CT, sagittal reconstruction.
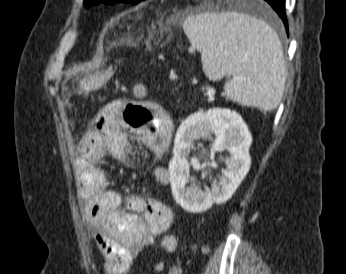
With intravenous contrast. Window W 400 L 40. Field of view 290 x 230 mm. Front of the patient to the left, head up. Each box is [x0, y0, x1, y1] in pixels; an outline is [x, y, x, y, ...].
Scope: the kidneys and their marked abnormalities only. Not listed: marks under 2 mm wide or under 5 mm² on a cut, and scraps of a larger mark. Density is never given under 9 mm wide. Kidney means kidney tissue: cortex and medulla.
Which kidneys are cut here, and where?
Left kidney [166, 105, 254, 215].
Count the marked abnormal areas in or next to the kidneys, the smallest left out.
Four.
- Area marked in the left renal sinus, at [196, 151, 209, 157]; like every area marked in the sinus, possibly part of the collecting system rather than a lesion.
- Marked area at the sinus of the left kidney, at [198, 156, 211, 162].
- Area marked in the left renal sinus, at [199, 167, 215, 175]; only its edge is cut here.
- Left renal abnormality, at point (216, 203); marked on only a few slices.